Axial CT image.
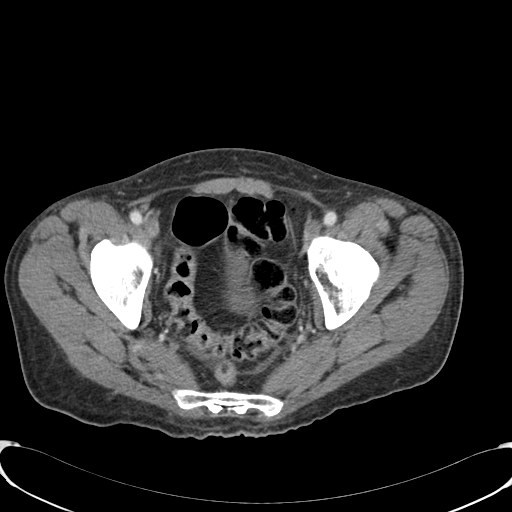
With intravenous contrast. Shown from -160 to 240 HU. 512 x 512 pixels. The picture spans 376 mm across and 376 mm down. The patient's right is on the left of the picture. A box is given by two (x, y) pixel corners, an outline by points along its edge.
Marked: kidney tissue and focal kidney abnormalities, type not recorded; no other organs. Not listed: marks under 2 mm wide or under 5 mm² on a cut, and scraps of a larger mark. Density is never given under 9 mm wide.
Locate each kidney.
This slice is roughly 13 cm below the level of the kidneys and shows no kidney.
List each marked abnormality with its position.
None.